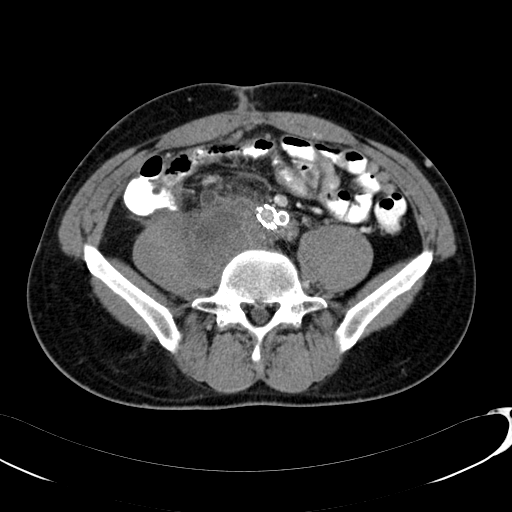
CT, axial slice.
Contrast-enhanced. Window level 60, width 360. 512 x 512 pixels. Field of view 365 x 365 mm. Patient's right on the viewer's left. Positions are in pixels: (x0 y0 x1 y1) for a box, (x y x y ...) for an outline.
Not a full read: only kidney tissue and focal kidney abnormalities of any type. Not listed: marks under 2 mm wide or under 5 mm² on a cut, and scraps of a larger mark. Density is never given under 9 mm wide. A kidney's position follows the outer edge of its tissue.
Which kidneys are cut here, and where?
This slice is roughly 5 cm below the level of the kidneys and shows no kidney.
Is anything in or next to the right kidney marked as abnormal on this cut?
No.
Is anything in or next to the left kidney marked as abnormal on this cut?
No.